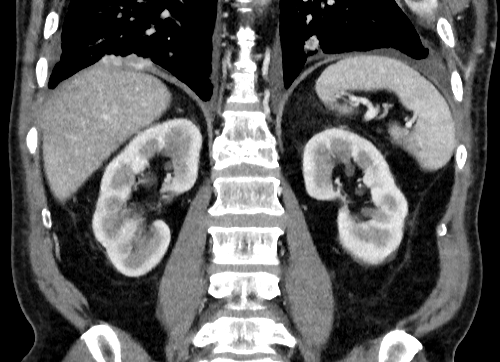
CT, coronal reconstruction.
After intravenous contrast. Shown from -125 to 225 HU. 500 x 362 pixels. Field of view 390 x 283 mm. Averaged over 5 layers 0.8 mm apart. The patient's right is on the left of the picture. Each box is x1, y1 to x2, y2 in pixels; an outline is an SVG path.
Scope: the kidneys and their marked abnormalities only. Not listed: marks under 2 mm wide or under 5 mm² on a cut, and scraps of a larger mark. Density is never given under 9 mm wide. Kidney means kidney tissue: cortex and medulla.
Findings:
Right kidney tissue: outline M176 118H185L191 120L200 131L201 149L199 153L197 179L190 190L183 194H172L168 190L170 184V175L173 172V169L171 167V158L164 151H162L155 155L149 161L148 165L142 172L136 177L128 199L125 202L123 207L131 214L136 227L143 233H147L152 228L155 221L161 218L169 227L170 239L167 250L159 263L144 276L138 278H130L122 274L110 261L105 254L104 247L97 239L93 228L92 223L96 211L97 201L101 191L102 178L107 166L137 134L155 125Z. Left kidney tissue: outline M327 128H343L350 132L360 135L373 144L383 155L389 166L390 172L393 175L395 184L402 192L407 201V216L405 219L403 235L399 246L392 254L382 262L372 264L361 260L349 252L339 240L337 218L340 208L342 206H346L354 216L362 220H367L369 218L365 215V211L372 209L374 207L370 191L363 182V171L353 160H351L348 163H343L338 159H336L334 161L332 181L335 189L339 194L338 198L332 201H319L314 199L307 192L303 175L304 149L308 141L315 134Z.